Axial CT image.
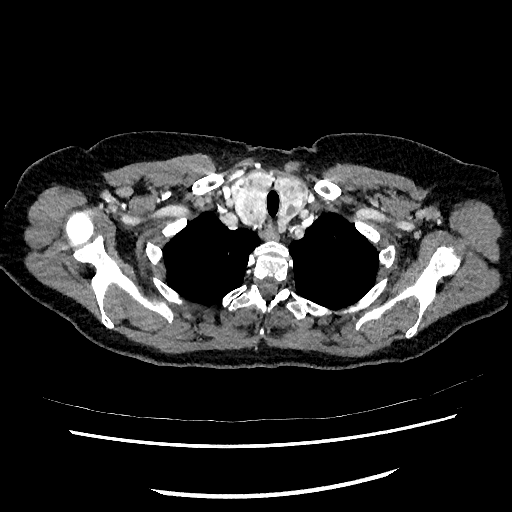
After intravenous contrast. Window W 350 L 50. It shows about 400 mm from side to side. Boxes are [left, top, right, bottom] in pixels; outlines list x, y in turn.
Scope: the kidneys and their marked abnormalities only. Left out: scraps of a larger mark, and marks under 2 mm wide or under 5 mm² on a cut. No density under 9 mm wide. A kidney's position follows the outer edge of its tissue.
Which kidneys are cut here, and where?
This slice is about 22 cm above the level of the kidneys and shows no kidney.
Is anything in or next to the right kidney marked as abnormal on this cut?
No.
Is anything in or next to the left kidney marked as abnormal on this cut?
No.